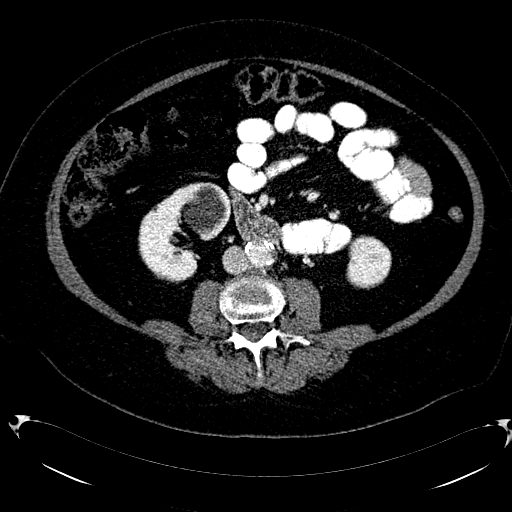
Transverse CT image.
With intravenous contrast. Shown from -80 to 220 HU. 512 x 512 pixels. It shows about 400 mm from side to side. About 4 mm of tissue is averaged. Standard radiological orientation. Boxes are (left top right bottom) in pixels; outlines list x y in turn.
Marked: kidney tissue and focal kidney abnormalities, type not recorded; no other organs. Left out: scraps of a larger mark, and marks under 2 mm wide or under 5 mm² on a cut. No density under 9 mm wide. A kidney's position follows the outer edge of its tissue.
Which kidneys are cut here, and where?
Right kidney tissue: outline (196 182 212 183 221 187 227 195 231 204 231 217 223 230 215 237 211 239 205 239 199 232 212 229 223 217 225 212 224 204 220 196 211 189 201 190 190 200 186 206 185 211 181 211 176 220 175 227 171 233 170 242 177 252 191 252 196 262 196 269 194 273 187 279 182 281 171 281 156 275 150 269 144 259 140 247 140 231 142 221 151 211 154 213 156 213 157 206 166 198 171 196 174 192). Left kidney (345 235 394 290), at the level of its lower third.
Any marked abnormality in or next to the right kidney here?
Yes. Focal lesion of the right kidney, anterolateral part, 0.6 x 0.4 cm, at (152 205 158 214). Focal lesion of the right kidney, anteromedial part, 3.5 x 2.9 cm, outline (203 189 212 189 220 195 224 203 225 213 223 218 213 229 197 232 192 230 186 224 184 220 184 211 190 199 197 192); about 5 HU inside, lower than the kidney tissue beside it (about 150 HU).
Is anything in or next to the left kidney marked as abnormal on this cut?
None to list on this cut.